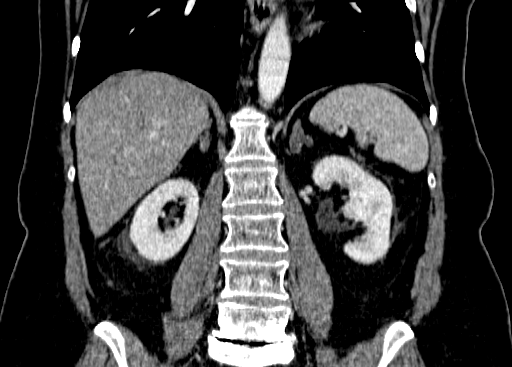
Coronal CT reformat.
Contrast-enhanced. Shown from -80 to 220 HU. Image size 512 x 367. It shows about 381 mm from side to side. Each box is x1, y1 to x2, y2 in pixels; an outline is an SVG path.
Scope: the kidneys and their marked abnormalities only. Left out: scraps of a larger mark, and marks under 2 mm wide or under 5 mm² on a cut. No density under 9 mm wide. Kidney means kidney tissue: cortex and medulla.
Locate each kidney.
Right kidney tissue: outline M170 179H183L185 181H189L195 187L199 198L197 220L194 223L191 233L188 235V238L181 247L179 252L173 258L167 262H152L144 258L138 247L130 240V228L132 226L134 214L138 206L153 190Z. Left kidney tissue: outline M333 155L338 157H347L354 161L362 169L379 181H381L387 187L391 195L392 208L390 225V248L388 249L384 258H382L379 262H374L372 264H360L349 258L345 253V242H351L359 238L366 230L358 220L346 218L343 215L345 202L350 201L352 199L349 197L347 187L342 184H332L330 186L320 187L316 184L313 179V173L317 163L319 161H322L325 157H331Z.
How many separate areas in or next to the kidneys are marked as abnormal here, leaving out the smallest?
None.
No focal abnormality is marked in either kidney on this image.